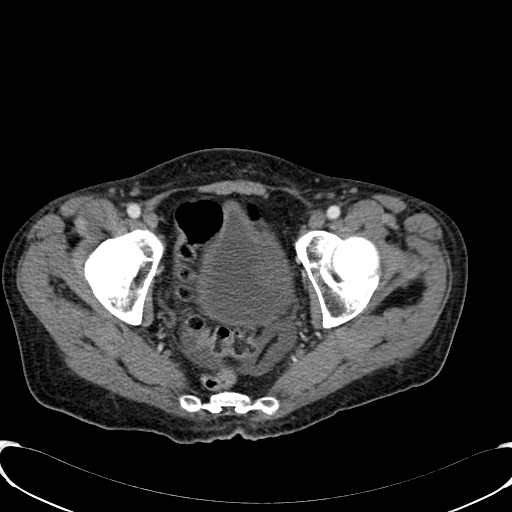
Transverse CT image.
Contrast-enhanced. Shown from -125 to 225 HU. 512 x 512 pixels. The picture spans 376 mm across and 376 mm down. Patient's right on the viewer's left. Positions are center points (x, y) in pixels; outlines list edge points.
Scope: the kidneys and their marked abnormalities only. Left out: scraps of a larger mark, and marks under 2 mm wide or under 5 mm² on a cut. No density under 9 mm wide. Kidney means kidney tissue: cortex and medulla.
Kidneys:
This slice is roughly 14 cm below the level of the kidneys and shows no kidney.